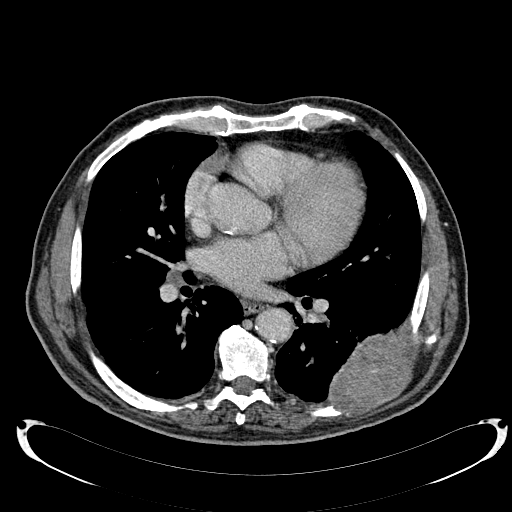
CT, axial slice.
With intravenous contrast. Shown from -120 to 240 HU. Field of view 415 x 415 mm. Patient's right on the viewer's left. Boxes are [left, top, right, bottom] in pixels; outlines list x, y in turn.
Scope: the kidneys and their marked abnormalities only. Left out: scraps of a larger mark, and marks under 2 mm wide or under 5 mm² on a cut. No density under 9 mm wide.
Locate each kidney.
No kidney is on this slice, which lies about 15 cm above the level of the kidneys.
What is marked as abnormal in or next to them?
None.